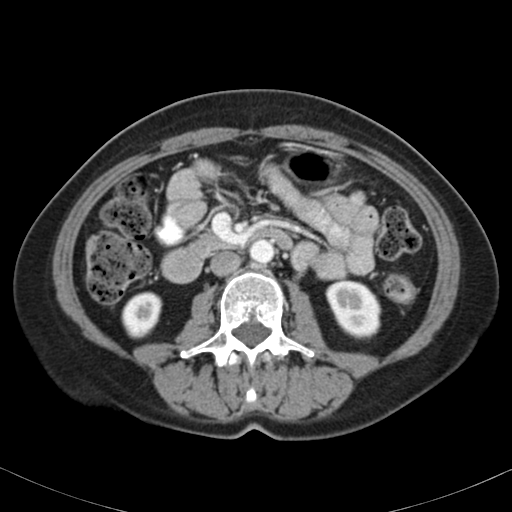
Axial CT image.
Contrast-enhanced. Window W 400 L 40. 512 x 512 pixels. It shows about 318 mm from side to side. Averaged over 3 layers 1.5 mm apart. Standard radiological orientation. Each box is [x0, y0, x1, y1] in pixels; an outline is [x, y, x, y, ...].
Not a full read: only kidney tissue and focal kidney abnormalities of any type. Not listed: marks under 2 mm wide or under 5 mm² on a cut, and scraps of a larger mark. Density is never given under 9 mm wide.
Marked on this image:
Right kidney tissue: outline [140, 293, 155, 294, 160, 300, 160, 312, 155, 325, 148, 332, 141, 337, 133, 337, 127, 332, 124, 326, 123, 310, 128, 301, 132, 297], at the level of its lower pole. Left kidney tissue: outline [340, 281, 355, 281, 367, 288, 374, 296, 380, 307, 380, 313, 378, 316, 379, 329, 377, 332, 368, 336, 358, 336, 347, 332, 340, 326, 326, 298, 327, 289, 331, 285]; the slice crosses its lower pole.
No focal abnormality is marked in either kidney on this image.